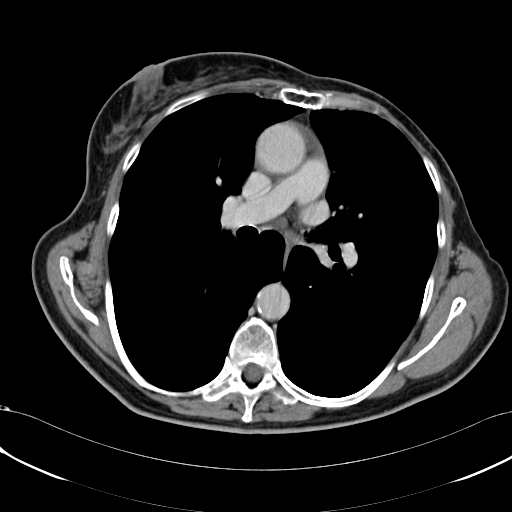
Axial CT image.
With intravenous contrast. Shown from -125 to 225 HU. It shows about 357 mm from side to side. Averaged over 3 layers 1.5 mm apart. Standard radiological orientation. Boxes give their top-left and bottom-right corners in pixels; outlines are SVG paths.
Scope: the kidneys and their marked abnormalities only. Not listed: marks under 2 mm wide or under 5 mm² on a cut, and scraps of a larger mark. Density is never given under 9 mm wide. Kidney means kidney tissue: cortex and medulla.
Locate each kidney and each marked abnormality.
No kidney is on this slice, which lies roughly 17 cm above the level of the kidneys.